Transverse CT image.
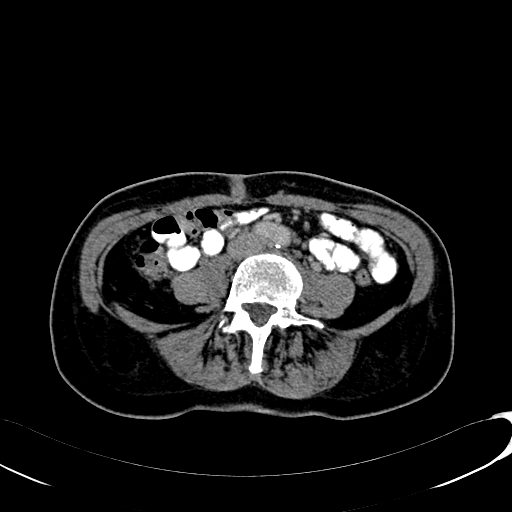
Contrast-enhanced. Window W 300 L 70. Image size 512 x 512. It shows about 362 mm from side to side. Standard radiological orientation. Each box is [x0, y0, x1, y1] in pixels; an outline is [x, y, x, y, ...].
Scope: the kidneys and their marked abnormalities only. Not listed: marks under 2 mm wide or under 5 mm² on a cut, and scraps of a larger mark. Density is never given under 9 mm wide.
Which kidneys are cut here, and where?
This slice is about 3 cm below the level of the kidneys and shows no kidney.
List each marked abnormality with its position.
None.